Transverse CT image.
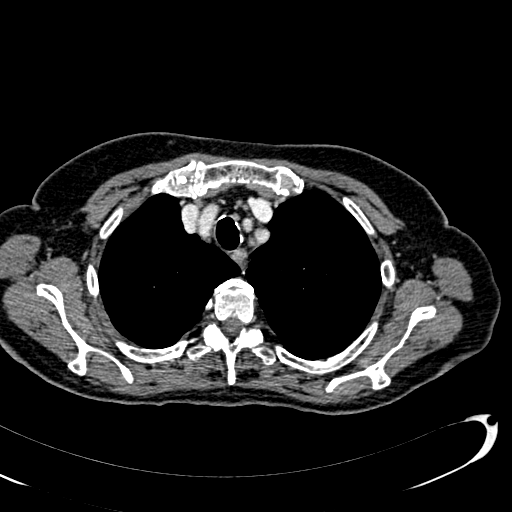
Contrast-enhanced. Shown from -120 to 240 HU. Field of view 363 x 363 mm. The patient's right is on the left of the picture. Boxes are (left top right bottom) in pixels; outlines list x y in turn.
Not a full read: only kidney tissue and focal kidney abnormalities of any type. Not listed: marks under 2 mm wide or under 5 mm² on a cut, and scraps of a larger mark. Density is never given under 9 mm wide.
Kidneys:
The slice lies above the level of the kidneys, by roughly 22 cm; no kidney tissue is cut.